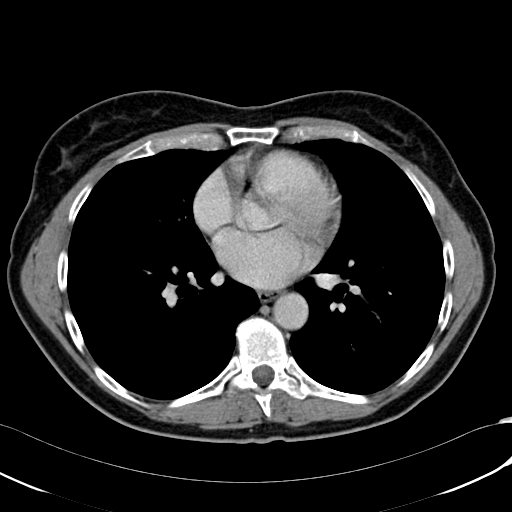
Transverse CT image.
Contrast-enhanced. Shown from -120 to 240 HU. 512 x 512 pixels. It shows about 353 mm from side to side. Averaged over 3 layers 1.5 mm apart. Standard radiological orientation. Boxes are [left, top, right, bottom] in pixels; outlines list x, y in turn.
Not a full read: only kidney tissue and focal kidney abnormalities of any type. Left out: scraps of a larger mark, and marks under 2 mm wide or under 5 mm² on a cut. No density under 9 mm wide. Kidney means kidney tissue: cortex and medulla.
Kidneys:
The slice lies above the level of the kidneys, by roughly 11 cm; no kidney tissue is cut.